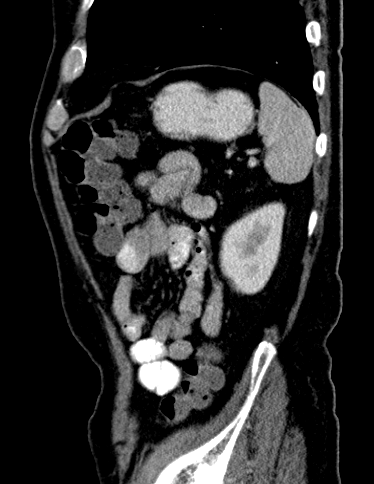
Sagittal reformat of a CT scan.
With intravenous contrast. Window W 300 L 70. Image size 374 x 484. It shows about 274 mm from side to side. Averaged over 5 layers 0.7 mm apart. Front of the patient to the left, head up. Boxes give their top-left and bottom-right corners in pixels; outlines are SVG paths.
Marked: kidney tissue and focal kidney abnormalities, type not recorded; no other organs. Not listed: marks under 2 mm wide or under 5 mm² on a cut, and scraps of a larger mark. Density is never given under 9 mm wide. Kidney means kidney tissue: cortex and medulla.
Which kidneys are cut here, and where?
Left kidney tissue: x1=217 y1=201 x2=287 y2=296.
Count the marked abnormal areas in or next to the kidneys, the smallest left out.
None.
No abnormality is recorded in the left kidney on this cut.